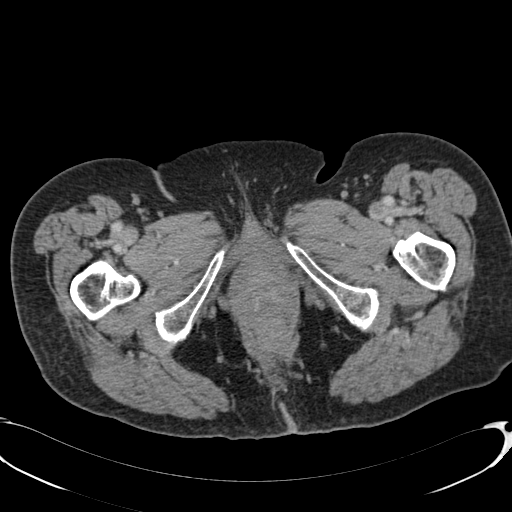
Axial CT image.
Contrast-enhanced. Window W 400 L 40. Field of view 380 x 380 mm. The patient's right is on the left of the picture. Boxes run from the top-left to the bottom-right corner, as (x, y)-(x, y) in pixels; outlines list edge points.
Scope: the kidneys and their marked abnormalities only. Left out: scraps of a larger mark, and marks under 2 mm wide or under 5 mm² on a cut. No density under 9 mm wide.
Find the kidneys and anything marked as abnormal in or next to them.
The slice lies below the level of the kidneys, by about 18 cm; no kidney tissue is cut.